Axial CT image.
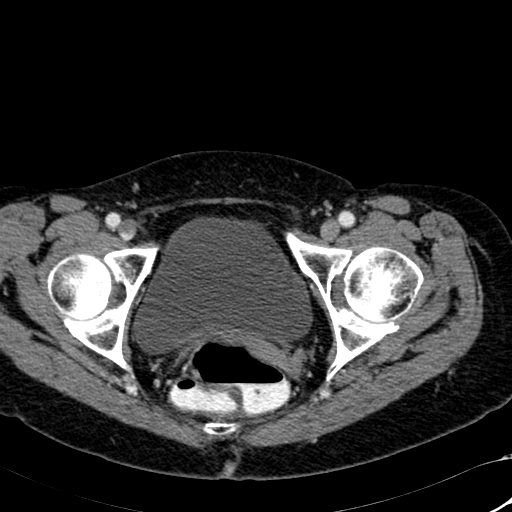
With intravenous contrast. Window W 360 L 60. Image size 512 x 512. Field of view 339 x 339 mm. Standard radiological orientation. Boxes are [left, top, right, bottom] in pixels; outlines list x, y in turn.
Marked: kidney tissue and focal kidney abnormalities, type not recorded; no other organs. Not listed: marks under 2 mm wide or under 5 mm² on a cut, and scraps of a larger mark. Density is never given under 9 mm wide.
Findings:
No kidney is on this slice, which lies roughly 16 cm below the level of the kidney.